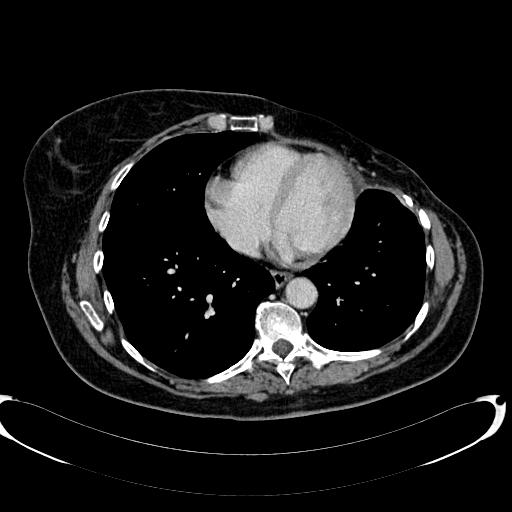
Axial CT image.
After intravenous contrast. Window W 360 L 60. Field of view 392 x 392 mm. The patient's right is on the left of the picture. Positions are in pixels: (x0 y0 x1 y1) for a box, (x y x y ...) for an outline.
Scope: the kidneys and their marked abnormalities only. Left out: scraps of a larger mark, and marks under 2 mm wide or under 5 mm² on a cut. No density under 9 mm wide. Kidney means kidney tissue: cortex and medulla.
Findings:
No kidney is on this slice, which lies about 9 cm above the level of the kidneys.